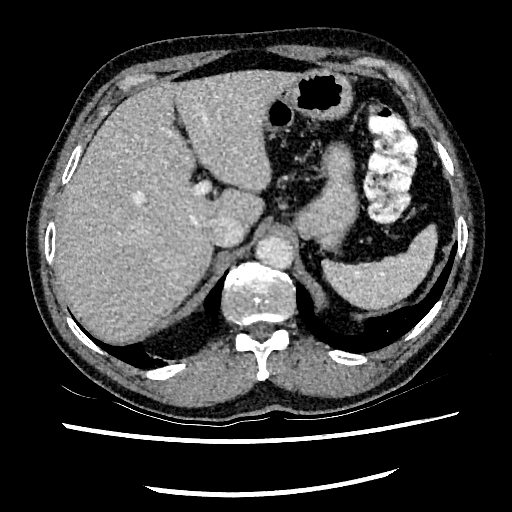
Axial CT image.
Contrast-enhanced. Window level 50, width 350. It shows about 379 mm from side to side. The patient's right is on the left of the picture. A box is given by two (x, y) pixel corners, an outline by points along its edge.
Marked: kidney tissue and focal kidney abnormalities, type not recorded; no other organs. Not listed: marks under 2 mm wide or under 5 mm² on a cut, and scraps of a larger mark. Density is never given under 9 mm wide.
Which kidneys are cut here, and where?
No kidney is on this slice, which lies less than 3 cm above the level of the kidneys.
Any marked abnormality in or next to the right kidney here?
No.
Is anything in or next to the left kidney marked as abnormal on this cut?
No.